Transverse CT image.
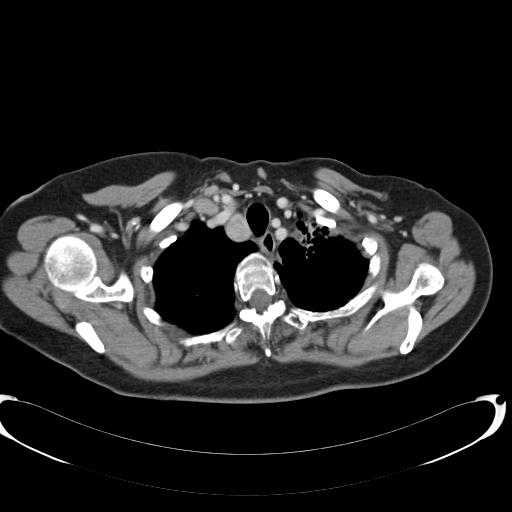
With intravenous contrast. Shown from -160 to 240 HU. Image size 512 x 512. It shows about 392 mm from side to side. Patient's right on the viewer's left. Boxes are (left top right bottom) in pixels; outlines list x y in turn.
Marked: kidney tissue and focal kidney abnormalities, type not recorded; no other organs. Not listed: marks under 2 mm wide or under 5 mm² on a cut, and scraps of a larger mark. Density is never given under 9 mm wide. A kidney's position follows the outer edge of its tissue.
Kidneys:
The slice lies above the level of the kidneys, by roughly 23 cm; no kidney tissue is cut.